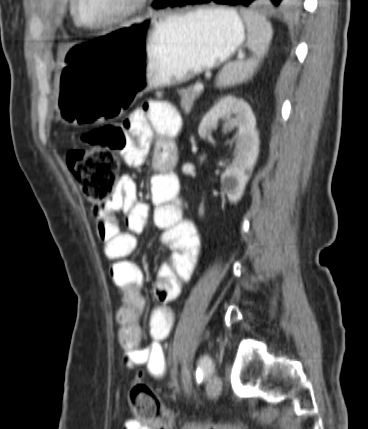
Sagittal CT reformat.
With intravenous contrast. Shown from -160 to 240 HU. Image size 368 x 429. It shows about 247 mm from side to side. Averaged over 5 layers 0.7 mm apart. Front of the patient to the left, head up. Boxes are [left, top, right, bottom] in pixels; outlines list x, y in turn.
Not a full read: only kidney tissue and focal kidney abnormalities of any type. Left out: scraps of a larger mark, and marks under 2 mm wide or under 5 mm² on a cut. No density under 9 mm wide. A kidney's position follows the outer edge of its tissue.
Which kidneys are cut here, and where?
Left kidney tissue: outline [228, 95, 237, 96, 239, 99, 245, 101, 249, 105, 255, 116, 256, 127, 259, 134, 259, 151, 255, 166, 253, 170, 248, 169, 245, 172, 249, 177, 245, 186, 242, 198, 236, 202, 231, 202, 226, 193, 232, 192, 235, 189, 238, 184, 236, 179, 233, 176, 227, 176, 223, 179, 222, 175, 230, 162, 231, 156, 235, 148, 236, 132, 234, 130, 228, 129, 223, 123, 221, 123, 211, 135, 210, 141, 204, 141, 201, 139, 198, 133, 201, 121, 210, 109, 223, 96].
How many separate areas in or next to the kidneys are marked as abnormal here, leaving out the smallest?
Two.
- 13 x 11 mm lesion of the left kidney, at [220, 175, 239, 193]; mean about 15 HU, near water density.
- Lesion of the left kidney, at [244, 168, 252, 177]; smaller than 5 mm in this plane.